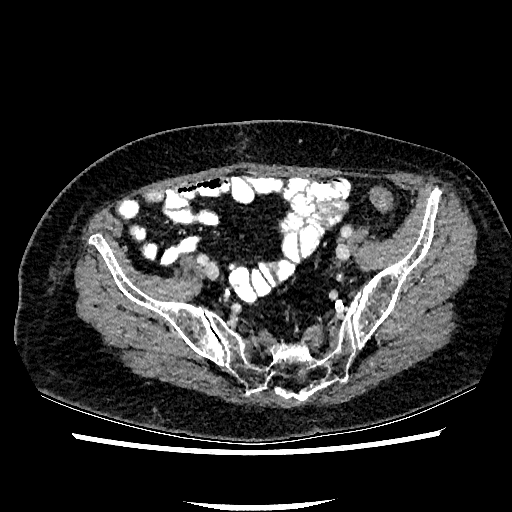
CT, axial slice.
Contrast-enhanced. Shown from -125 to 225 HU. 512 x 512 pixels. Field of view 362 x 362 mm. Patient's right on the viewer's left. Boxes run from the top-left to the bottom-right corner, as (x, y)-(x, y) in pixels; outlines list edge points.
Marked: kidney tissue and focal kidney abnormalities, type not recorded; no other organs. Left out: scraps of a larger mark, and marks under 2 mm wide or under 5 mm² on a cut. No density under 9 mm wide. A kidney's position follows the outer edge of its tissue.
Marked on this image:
This slice is roughly 9 cm below the level of the kidneys and shows no kidney.